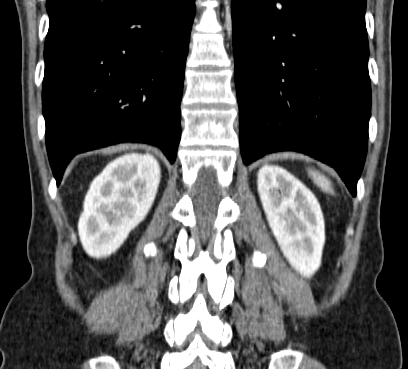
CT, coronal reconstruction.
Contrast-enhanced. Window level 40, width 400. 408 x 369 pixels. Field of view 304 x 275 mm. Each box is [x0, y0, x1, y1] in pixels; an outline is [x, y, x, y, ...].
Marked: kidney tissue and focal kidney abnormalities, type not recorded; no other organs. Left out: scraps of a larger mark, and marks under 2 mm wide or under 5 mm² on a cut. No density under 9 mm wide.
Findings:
Right kidney tissue: outline [124, 153, 152, 153, 160, 164, 160, 185, 158, 187, 157, 194, 152, 206, 139, 224, 131, 231, 119, 249, 116, 250, 110, 256, 108, 256, 107, 258, 92, 258, 84, 249, 80, 241, 79, 232, 77, 228, 81, 212, 84, 207, 84, 200, 94, 179, 112, 161, 120, 157]. Left kidney tissue: outline [268, 163, 272, 165, 280, 165, 284, 169, 286, 169, 314, 194, 314, 196, 317, 198, 320, 204, 321, 211, 324, 216, 325, 246, 322, 251, 321, 266, 313, 278, 302, 278, 294, 270, 283, 256, 282, 251, 278, 246, 278, 243, 274, 238, 274, 235, 268, 225, 266, 215, 264, 213, 262, 203, 260, 201, 258, 194, 258, 171, 263, 165].
No focal abnormality is marked in either kidney on this image.